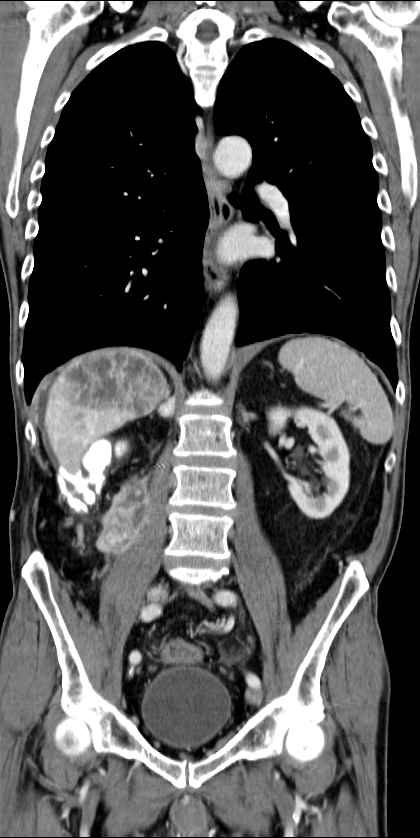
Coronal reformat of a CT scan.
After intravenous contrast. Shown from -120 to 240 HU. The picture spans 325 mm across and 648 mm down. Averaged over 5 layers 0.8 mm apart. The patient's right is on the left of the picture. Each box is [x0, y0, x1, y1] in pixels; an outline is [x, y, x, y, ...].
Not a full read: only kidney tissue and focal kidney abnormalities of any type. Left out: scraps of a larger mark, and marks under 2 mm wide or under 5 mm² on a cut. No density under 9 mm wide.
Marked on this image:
No right kidney on this image. Left kidney tissue: in two parts, outline [278, 407, 289, 410, 291, 412, 291, 416, 286, 421, 285, 425, 281, 429, 279, 429, 277, 431, 273, 431, 271, 428, 271, 421, 269, 417, 269, 413, 272, 409, 275, 409] and outline [302, 408, 316, 409, 332, 417, 338, 425, 349, 451, 348, 491, 342, 502, 335, 509, 334, 512, 328, 518, 322, 520, 308, 518, 300, 510, 291, 496, 289, 490, 290, 481, 296, 481, 307, 487, 308, 492, 313, 495, 323, 494, 326, 489, 326, 479, 321, 467, 322, 460, 320, 450, 312, 440, 308, 432, 307, 426, 300, 421, 296, 421, 294, 418, 294, 413, 298, 409].
The left kidney shows no marked focal abnormality here.